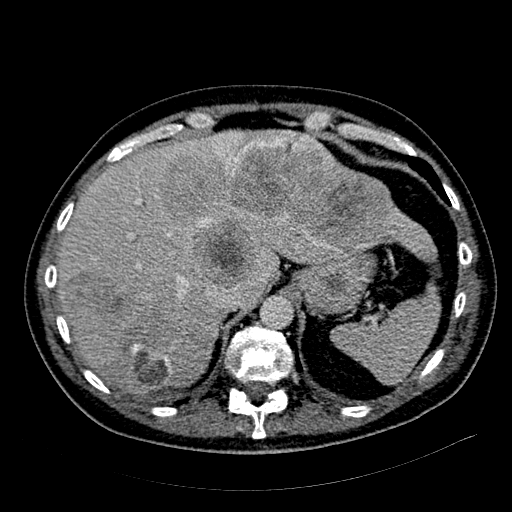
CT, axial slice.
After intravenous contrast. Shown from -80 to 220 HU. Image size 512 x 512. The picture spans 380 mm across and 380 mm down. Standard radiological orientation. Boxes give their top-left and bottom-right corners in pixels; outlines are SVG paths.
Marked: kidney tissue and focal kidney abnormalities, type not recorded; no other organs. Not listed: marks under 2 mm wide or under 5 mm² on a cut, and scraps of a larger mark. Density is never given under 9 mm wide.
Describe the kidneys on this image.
This slice is less than 3 cm above the level of the kidneys and shows no kidney.